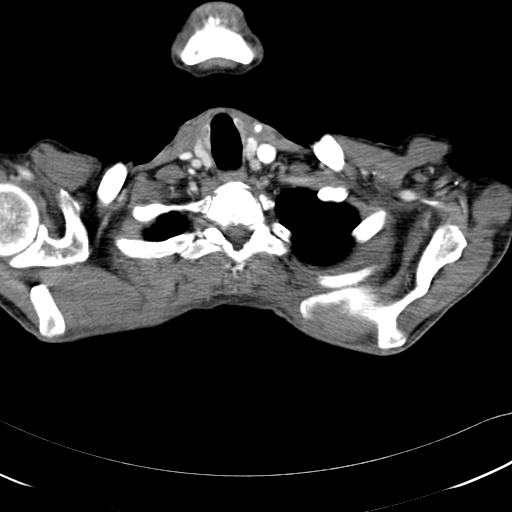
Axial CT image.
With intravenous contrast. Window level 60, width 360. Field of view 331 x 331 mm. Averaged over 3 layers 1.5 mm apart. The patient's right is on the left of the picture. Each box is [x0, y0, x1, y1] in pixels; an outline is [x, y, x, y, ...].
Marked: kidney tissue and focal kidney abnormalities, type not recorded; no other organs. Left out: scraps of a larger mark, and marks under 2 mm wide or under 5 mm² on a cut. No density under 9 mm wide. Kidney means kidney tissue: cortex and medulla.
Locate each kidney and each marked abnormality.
This slice is about 23 cm above the level of the kidneys and shows no kidney.